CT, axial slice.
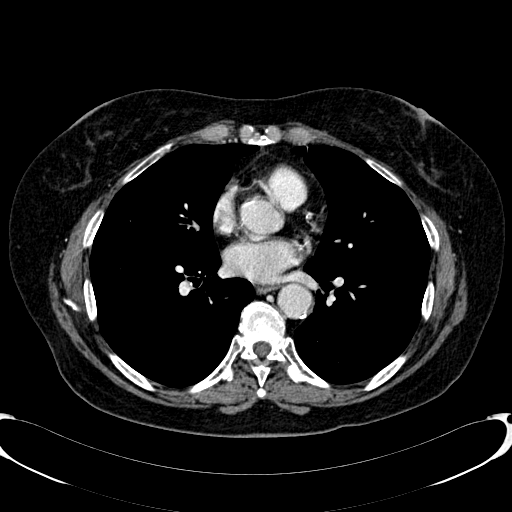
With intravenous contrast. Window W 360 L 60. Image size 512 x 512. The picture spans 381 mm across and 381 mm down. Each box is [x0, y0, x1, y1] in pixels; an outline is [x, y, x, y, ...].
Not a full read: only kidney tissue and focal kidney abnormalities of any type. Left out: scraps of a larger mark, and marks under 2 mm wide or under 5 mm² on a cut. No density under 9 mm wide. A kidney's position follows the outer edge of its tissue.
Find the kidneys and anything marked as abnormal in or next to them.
No kidney is on this slice, which lies about 11 cm above the level of the kidney.